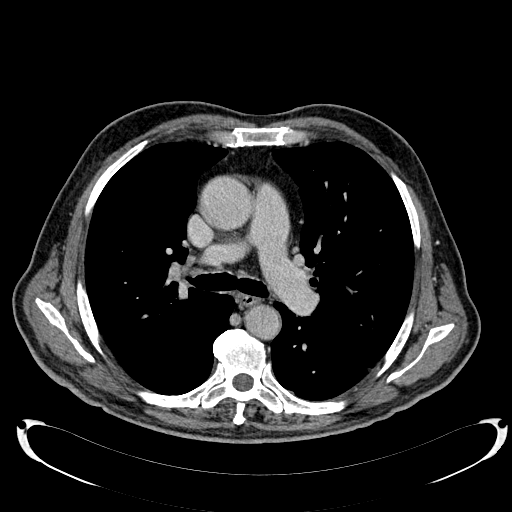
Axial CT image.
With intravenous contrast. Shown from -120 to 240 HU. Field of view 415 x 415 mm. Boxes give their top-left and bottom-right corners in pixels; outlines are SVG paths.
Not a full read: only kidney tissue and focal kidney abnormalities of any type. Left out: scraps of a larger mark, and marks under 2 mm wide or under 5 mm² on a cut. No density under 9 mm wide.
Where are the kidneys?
This slice is roughly 19 cm above the level of the kidneys and shows no kidney.
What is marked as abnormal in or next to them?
None.